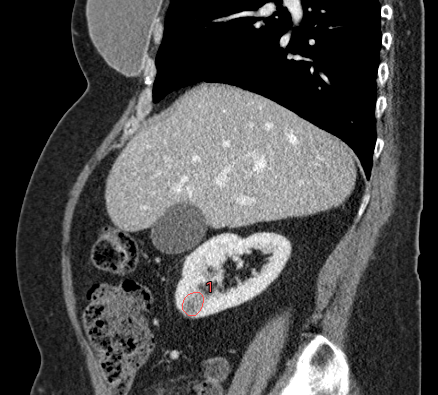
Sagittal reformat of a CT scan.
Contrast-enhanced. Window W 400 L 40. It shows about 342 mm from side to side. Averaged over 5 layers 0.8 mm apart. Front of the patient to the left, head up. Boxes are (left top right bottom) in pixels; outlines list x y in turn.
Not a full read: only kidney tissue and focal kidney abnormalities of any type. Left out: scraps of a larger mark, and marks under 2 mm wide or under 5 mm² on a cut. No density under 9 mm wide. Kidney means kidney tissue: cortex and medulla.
Right kidney tissue: outline (265 231 273 231 286 238 290 243 291 253 282 271 261 293 240 305 204 317 197 317 194 315 198 311 202 302 202 299 198 294 191 295 187 298 184 305 186 314 183 314 178 309 176 294 178 284 182 278 183 268 190 255 200 246 213 237 223 233 231 233 242 239 245 239 255 234 263 233).
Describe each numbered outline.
1. Focal lesion of the right kidney, anterior part, 18 by 13 mm, attenuation near 65 HU, hypodense to the adjacent parenchyma (145 HU).